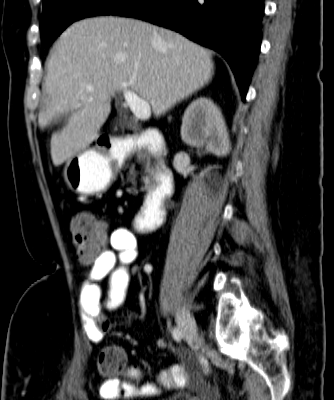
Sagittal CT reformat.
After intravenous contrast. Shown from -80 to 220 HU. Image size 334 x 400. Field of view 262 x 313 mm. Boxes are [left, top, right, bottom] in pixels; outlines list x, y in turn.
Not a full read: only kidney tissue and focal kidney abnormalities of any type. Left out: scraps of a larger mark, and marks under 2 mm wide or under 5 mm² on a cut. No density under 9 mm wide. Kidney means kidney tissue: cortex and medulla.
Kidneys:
Right kidney tissue: outline [199, 97, 208, 98, 214, 102, 221, 110, 223, 124, 229, 136, 228, 139, 231, 142, 230, 146, 232, 149, 223, 158, 202, 147, 189, 146, 182, 139, 182, 117, 191, 102].
No focal abnormality is marked in the right kidney on this image.